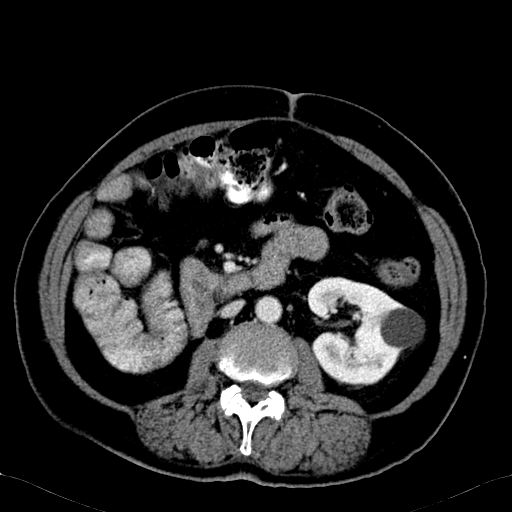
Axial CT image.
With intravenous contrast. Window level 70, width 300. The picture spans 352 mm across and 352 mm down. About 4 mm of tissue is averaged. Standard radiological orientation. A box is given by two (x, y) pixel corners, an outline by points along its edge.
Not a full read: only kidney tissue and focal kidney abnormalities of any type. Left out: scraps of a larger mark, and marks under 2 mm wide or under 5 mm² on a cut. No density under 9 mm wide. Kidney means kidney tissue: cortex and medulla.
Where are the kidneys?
There is no right kidney. Left kidney tissue: outline (328, 278) (346, 278) (354, 282) (363, 283) (381, 289) (401, 307) (390, 311) (382, 318) (380, 322) (380, 331) (384, 341) (392, 347) (399, 348) (401, 353) (397, 357) (389, 371) (380, 380) (373, 384) (347, 384) (334, 379) (325, 372) (314, 354) (313, 341) (314, 342) (319, 336) (326, 331) (332, 331) (340, 336) (345, 337) (349, 342) (355, 342) (356, 346) (357, 341) (357, 332) (362, 324) (363, 312) (347, 300) (338, 299) (331, 308) (328, 316) (317, 316) (310, 308) (308, 303) (308, 294) (320, 281); the slice crosses its middle third.
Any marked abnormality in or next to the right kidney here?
No.
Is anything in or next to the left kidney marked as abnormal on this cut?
Yes. Focal lesion of the left kidney, lateral part, 3.2 x 3.0 cm, outline (404, 306) (413, 310) (424, 320) (426, 331) (424, 337) (419, 343) (414, 346) (410, 346) (404, 350) (400, 350) (398, 348) (391, 347) (384, 342) (380, 332) (380, 321) (382, 317) (389, 311) (397, 308) (402, 308); attenuation near 5 HU, near water density.